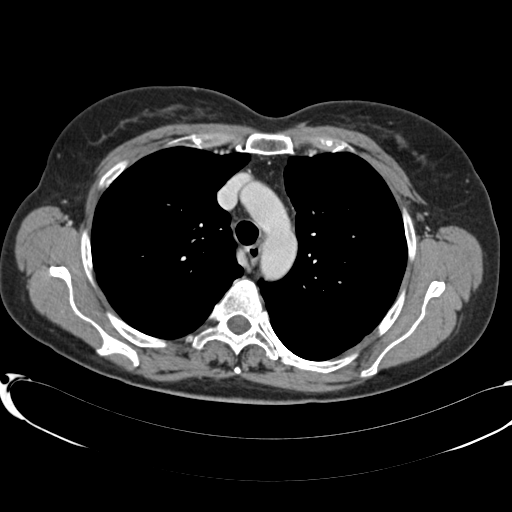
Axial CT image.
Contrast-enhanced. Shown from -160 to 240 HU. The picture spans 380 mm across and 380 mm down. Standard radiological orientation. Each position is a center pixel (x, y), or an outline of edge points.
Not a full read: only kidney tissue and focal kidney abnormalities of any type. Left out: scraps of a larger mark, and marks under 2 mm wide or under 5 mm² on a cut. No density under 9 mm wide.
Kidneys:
The slice lies above the level of the kidneys, by roughly 22 cm; no kidney tissue is cut.